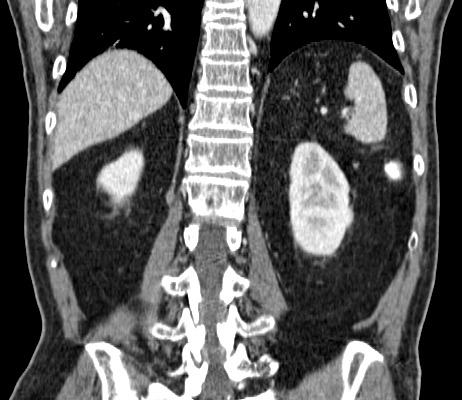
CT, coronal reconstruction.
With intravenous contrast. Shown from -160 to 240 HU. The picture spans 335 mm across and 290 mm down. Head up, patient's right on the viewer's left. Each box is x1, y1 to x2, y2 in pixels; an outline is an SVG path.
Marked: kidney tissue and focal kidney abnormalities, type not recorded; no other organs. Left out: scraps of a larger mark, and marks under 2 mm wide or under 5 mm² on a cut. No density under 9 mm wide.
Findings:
Right kidney x1=95 y1=149 x2=145 y2=209. The left renal parenchyma is at x1=287 y1=139 x2=356 y2=259.
No lesion is recorded in either kidney on this cut.